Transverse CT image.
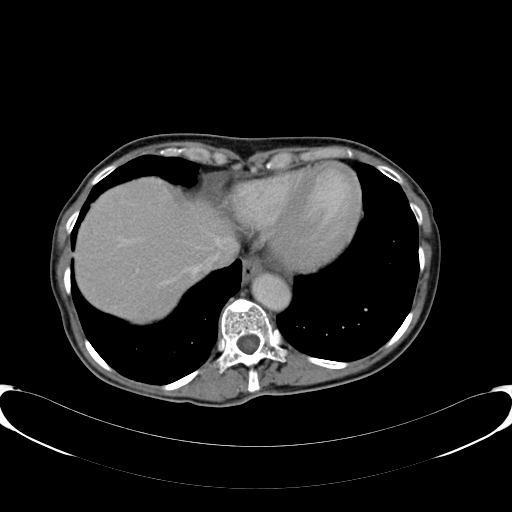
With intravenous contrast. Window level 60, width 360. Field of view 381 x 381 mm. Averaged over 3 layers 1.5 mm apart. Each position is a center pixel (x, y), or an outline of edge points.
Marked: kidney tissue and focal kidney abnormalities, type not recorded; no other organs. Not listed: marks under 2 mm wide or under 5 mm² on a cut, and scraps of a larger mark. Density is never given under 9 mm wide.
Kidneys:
No kidney is on this slice, which lies about 4 cm above the level of the kidneys.